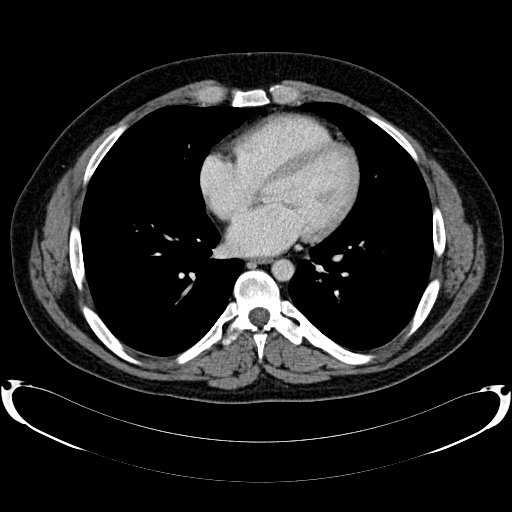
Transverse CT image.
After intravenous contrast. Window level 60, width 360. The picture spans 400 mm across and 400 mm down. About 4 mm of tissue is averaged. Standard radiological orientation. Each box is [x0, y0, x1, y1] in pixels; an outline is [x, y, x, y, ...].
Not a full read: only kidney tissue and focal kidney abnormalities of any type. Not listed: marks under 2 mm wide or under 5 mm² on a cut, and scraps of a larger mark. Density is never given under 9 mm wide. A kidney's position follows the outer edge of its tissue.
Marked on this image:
No kidney is on this slice, which lies about 12 cm above the level of the kidneys.